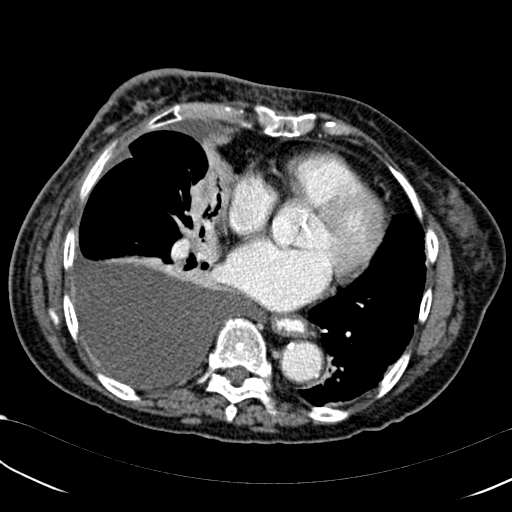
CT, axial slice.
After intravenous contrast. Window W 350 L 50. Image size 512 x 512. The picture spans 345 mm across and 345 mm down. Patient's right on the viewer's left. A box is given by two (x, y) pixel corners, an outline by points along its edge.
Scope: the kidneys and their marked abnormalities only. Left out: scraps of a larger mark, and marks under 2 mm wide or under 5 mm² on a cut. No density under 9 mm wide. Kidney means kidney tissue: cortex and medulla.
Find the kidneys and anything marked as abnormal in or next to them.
This slice is roughly 8 cm above the level of the kidney and shows no kidney.